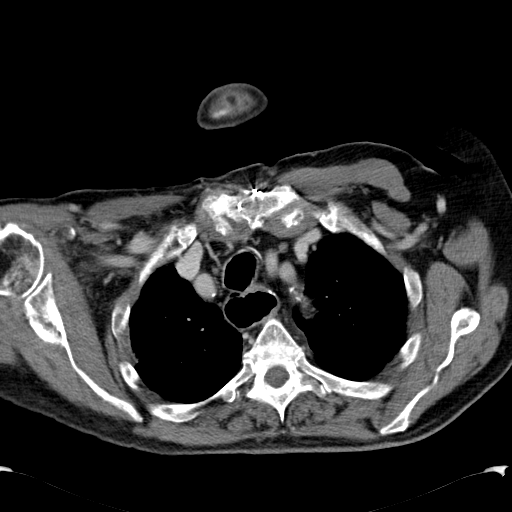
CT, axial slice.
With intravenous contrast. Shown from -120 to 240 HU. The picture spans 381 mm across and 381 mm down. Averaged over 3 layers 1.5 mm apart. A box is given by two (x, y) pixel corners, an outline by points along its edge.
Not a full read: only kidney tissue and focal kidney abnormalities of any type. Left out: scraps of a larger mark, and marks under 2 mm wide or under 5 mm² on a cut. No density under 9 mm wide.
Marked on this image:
This slice is roughly 22 cm above the level of the kidneys and shows no kidney.